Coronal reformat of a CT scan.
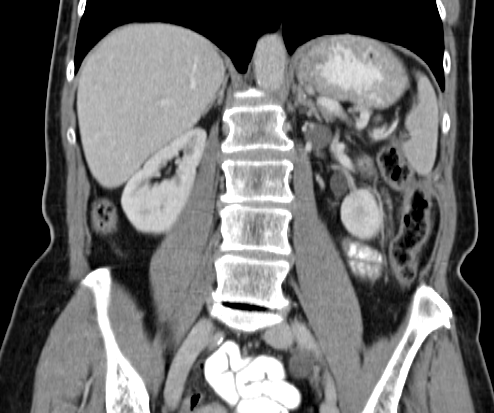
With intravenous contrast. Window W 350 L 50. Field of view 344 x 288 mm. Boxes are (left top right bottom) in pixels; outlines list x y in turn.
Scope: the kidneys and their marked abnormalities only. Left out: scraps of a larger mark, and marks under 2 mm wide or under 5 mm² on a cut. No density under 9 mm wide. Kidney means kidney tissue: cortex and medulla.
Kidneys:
Right kidney (119 126 208 235). The left renal parenchyma is at (339 189 386 242).
No abnormality is recorded in either kidney on this cut.